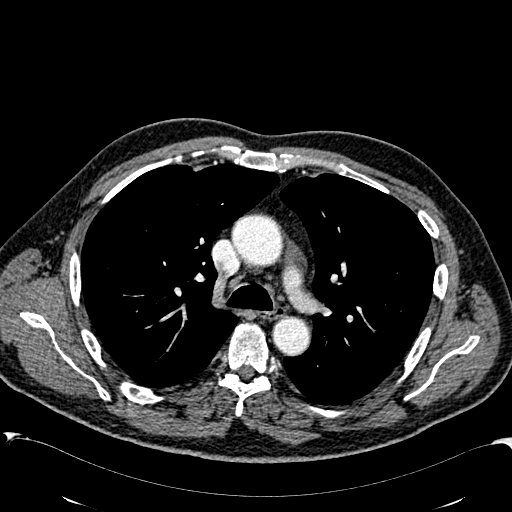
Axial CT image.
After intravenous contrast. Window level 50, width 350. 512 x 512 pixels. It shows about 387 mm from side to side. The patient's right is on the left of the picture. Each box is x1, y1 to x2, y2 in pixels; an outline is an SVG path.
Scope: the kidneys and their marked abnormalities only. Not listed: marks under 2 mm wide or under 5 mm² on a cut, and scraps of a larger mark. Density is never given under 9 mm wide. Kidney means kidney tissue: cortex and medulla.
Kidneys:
No kidney is on this slice, which lies about 16 cm above the level of the kidneys.